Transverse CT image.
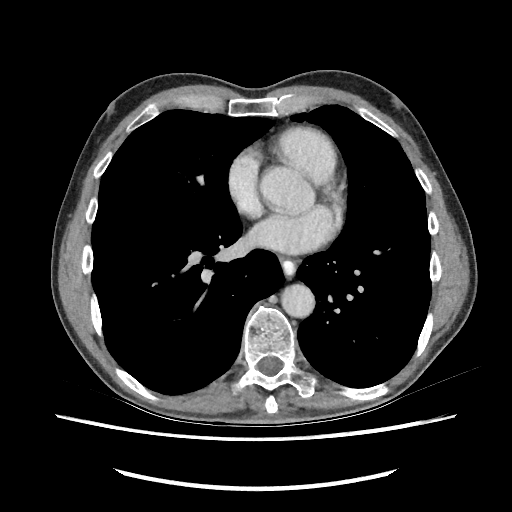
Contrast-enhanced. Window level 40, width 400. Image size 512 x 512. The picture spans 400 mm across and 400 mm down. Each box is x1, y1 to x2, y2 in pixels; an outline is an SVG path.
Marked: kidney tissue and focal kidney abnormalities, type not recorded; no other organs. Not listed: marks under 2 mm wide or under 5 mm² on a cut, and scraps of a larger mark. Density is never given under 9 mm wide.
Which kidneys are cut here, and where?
No kidney is on this slice, which lies about 9 cm above the level of the kidneys.
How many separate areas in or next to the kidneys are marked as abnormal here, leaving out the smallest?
None.